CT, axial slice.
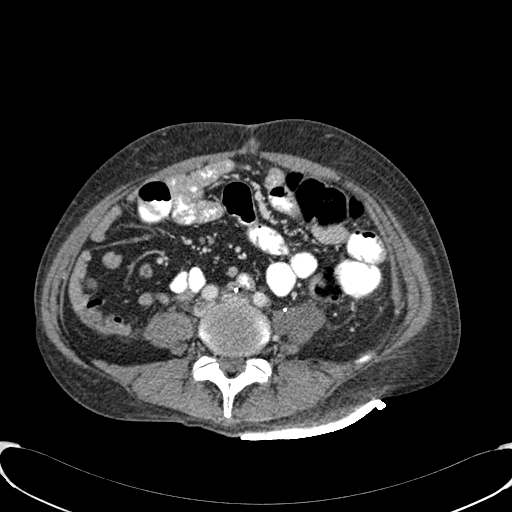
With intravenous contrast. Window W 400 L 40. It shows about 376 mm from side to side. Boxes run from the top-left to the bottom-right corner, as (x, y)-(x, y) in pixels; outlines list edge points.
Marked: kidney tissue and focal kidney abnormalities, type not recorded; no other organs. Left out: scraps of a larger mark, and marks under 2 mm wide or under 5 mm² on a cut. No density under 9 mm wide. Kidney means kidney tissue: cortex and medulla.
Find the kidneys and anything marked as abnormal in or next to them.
No kidney is on this slice, which lies about 3 cm below the level of the kidneys.